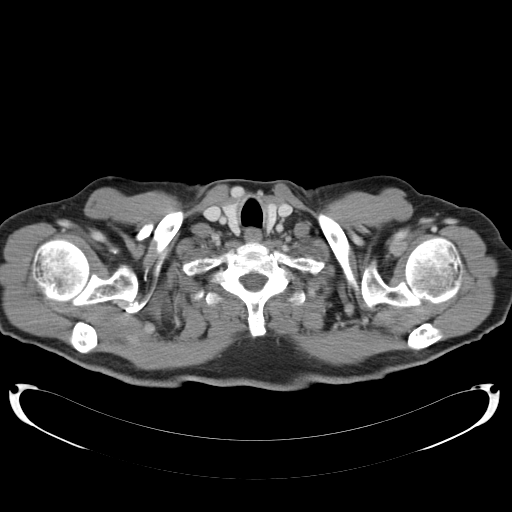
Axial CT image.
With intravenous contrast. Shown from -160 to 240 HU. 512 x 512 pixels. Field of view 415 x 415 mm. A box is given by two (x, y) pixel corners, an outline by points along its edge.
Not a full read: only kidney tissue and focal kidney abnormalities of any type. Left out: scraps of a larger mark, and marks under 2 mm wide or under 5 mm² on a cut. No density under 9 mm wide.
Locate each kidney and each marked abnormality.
This slice is about 25 cm above the level of the kidneys and shows no kidney.